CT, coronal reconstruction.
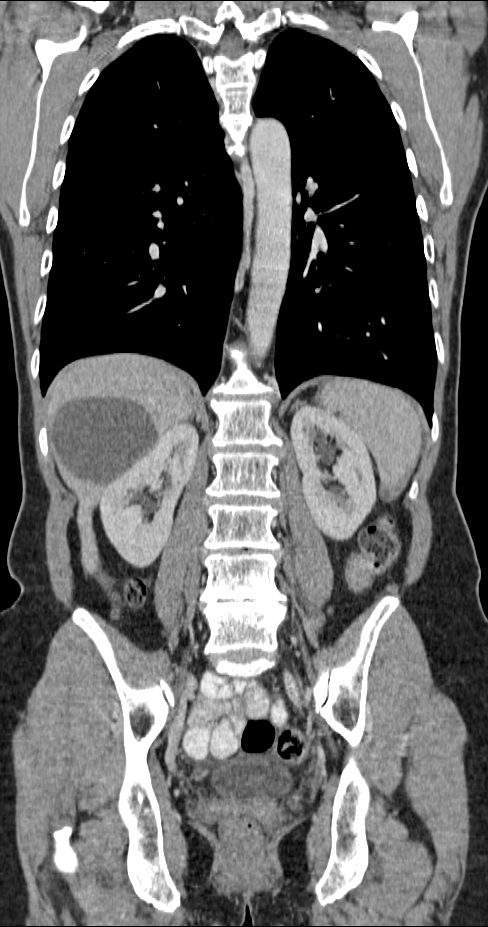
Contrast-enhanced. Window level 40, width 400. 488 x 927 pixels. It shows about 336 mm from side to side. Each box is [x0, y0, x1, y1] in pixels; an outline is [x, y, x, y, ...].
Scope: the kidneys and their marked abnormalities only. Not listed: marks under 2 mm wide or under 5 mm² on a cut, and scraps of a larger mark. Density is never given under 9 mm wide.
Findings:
Right kidney tissue: outline [182, 424, 188, 424, 191, 426, 196, 431, 196, 434, 198, 436, 198, 446, 196, 451, 194, 468, 189, 480, 182, 488, 180, 494, 175, 499, 170, 532, 167, 536, 167, 540, 163, 546, 163, 549, 153, 563, 148, 566, 134, 566, 129, 561, 124, 559, 106, 533, 107, 532, 103, 524, 101, 513, 103, 492, 105, 488, 111, 484, 112, 481, 115, 479, 119, 479, 123, 476, 145, 455, 149, 453, 157, 445, 167, 431, 170, 431]. Left kidney tissue: outline [304, 407, 313, 407, 315, 409, 319, 409, 321, 411, 329, 413, 335, 418, 339, 418, 358, 435, 365, 445, 370, 457, 376, 485, 375, 505, 364, 519, 362, 524, 353, 532, 352, 535, 342, 540, 331, 537, 320, 530, 321, 528, 312, 515, 311, 510, 304, 496, 302, 487, 304, 473, 299, 467, 299, 460, 296, 455, 291, 437, 292, 422, 298, 411].
No abnormality is recorded in either kidney on this cut.